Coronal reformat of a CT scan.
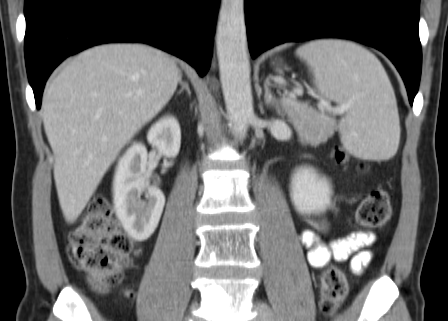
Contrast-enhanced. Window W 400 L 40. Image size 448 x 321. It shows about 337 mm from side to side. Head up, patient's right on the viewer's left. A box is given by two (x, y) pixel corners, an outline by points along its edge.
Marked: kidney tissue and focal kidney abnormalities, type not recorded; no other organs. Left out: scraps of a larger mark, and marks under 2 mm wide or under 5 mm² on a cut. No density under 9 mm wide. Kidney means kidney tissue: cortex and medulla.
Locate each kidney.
Right kidney tissue: in two parts, outline (138, 142) (146, 144) (148, 152) (146, 179) (151, 184) (160, 189) (165, 197) (165, 205) (161, 218) (154, 232) (144, 241) (134, 240) (127, 233) (122, 224) (117, 219) (115, 202) (116, 197) (114, 190) (115, 189) (112, 187) (115, 184) (115, 174) (117, 172) (116, 166) (120, 158) (130, 146) and outline (165, 116) (173, 116) (176, 118) (181, 128) (181, 147) (178, 153) (172, 158) (163, 157) (158, 150) (147, 141) (147, 134) (150, 128). The left renal parenchyma is at (288, 165)-(334, 216).
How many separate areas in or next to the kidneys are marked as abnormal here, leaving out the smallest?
None.
No focal lesion is recorded in either kidney on this cut.